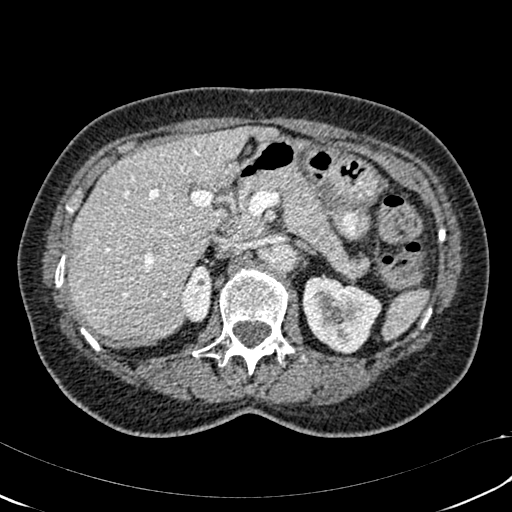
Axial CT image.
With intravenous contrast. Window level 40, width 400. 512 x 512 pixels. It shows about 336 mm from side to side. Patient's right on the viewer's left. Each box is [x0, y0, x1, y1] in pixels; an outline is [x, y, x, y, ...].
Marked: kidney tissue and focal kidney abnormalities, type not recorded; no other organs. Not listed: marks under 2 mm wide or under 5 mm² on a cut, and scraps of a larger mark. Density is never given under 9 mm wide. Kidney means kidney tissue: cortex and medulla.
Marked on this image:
Right kidney tissue: outline [201, 266, 208, 269, 212, 281, 211, 305, 205, 319, 199, 322, 193, 322, 186, 316, 183, 310, 182, 294, 193, 271], cut through its upper pole. Left kidney tissue: outline [314, 278, 334, 280, 337, 281, 343, 287, 354, 287, 372, 296, 379, 302, 381, 310, 375, 318, 368, 336, 358, 349, 345, 353, 339, 352, 323, 342, 312, 331, 307, 322, 306, 314, 303, 308, 303, 299, 304, 290, 307, 282, 310, 279], at the level of its upper pole.
No abnormality is recorded in either kidney on this cut.